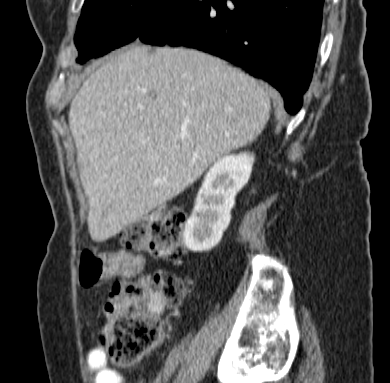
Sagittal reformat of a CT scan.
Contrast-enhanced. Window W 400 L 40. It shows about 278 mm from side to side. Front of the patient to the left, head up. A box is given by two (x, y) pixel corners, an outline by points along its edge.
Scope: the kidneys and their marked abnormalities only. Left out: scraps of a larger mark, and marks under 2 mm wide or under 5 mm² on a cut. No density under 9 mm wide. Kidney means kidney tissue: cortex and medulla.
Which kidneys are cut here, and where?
Right kidney tissue: (180, 152)-(256, 254).
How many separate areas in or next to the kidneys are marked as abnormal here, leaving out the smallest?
None to list on this cut.